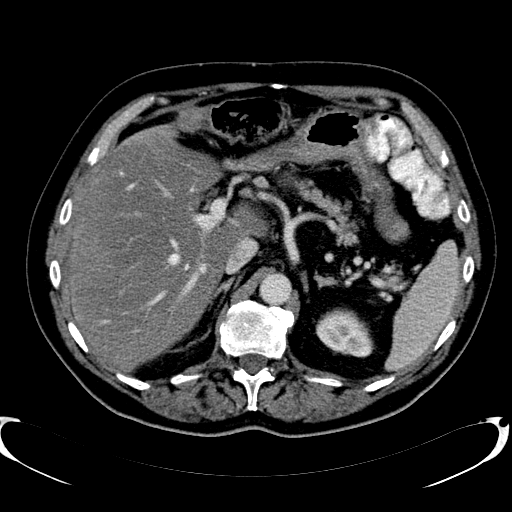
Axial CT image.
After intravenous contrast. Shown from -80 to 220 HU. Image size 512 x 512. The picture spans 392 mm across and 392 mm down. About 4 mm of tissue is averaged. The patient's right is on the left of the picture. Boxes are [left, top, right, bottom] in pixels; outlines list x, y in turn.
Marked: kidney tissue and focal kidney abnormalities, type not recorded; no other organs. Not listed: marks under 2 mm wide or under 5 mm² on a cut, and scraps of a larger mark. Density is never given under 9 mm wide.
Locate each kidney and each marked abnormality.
The right kidney is not seen on this cut. Left kidney tissue: [314, 308, 376, 359], cut through its upper pole.
No focal abnormality is marked in the left kidney on this image.